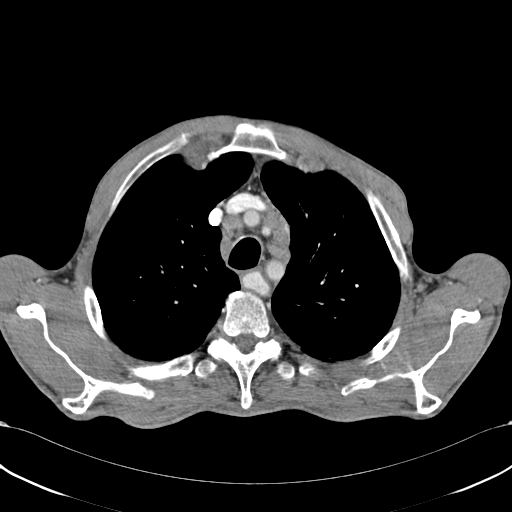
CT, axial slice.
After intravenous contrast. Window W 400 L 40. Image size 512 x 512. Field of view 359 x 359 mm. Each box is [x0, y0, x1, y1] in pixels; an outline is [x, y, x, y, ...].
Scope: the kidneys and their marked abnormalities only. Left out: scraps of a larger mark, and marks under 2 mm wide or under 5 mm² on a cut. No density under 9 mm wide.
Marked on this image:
No kidney is on this slice, which lies roughly 26 cm above the level of the kidney.